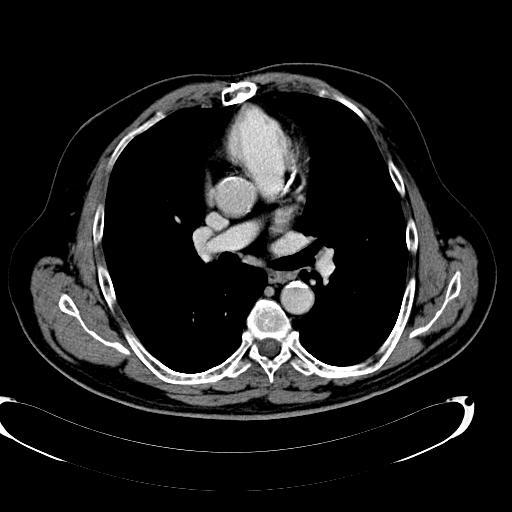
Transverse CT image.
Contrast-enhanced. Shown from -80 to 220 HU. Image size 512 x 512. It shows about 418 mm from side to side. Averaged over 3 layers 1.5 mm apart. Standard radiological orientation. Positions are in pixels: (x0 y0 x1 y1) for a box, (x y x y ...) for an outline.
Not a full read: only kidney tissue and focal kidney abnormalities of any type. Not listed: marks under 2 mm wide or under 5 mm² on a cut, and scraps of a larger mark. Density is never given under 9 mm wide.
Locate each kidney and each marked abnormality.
The slice lies above the level of the kidneys, by roughly 15 cm; no kidney tissue is cut.